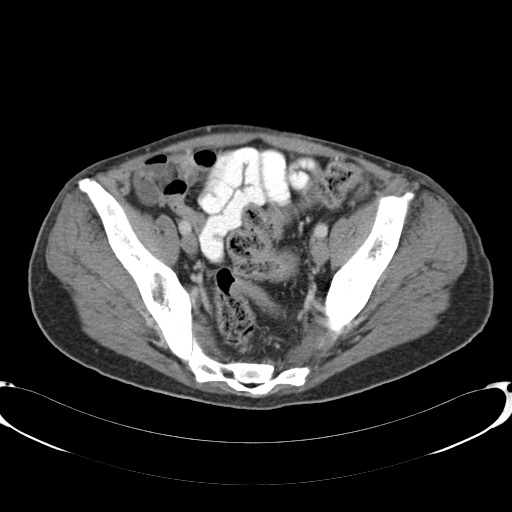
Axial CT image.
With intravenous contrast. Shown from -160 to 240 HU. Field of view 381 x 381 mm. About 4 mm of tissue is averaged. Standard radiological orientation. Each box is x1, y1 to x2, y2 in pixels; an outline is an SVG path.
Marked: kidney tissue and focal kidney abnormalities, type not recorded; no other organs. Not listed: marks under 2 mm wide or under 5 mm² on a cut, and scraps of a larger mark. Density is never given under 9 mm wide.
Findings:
The slice lies below the level of the kidneys, by about 13 cm; no kidney tissue is cut.